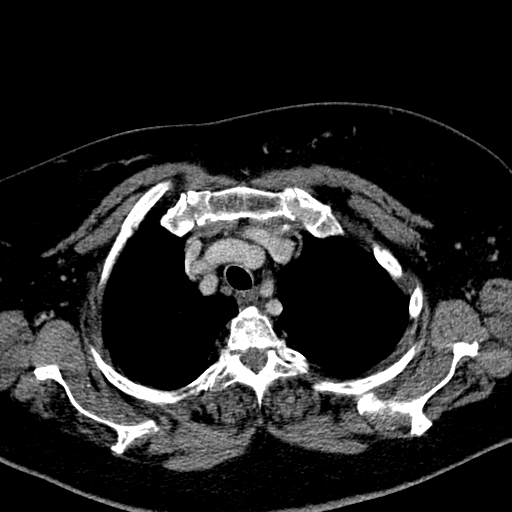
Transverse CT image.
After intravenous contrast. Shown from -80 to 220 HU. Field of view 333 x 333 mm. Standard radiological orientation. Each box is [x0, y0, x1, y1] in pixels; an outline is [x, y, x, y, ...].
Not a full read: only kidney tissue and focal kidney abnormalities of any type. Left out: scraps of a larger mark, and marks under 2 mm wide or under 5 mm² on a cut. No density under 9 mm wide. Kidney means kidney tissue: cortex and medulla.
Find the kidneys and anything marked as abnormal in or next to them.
The slice lies above the level of the kidneys, by about 21 cm; no kidney tissue is cut.